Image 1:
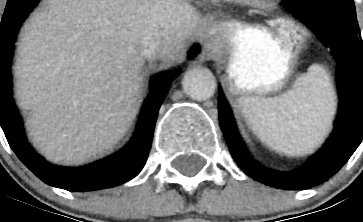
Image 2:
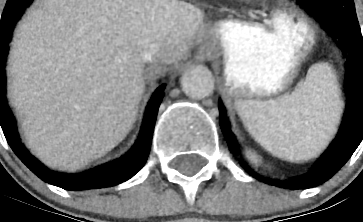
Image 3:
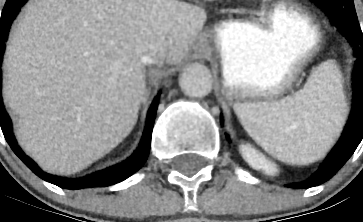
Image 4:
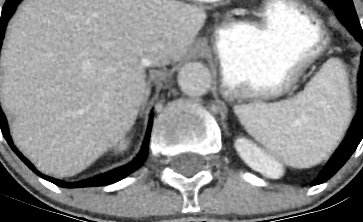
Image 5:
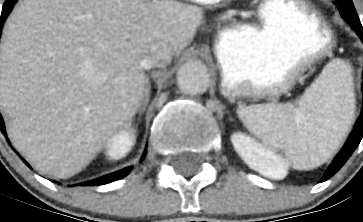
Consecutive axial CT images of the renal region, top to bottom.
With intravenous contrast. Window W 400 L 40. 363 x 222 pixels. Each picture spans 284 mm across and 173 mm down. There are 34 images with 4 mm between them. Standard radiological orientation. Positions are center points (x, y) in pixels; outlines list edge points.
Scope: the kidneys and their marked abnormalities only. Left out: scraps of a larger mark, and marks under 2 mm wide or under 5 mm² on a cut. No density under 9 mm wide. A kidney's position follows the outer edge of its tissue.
Left kidney: first seen on image 2. Right kidney: first seen on image 5. On image 2, left kidney center (253, 157). Images 1 to 5: no focal lesion recorded.
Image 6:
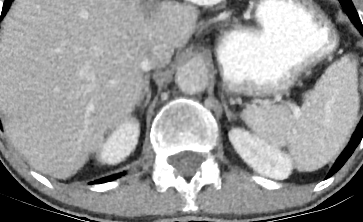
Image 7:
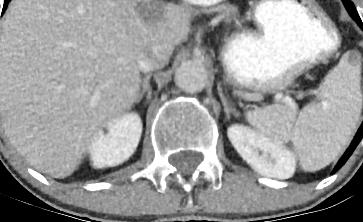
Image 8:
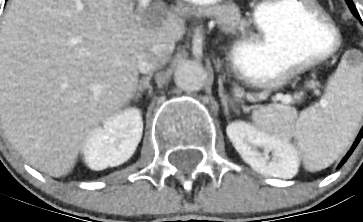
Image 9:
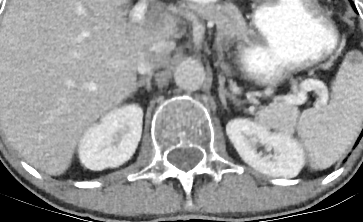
Image 7: right kidney center (117, 140) and left kidney center (261, 153). Images 6 to 9: no focal lesion recorded.
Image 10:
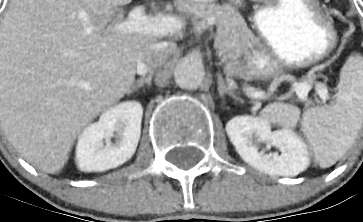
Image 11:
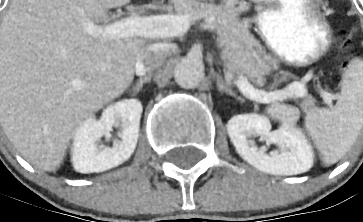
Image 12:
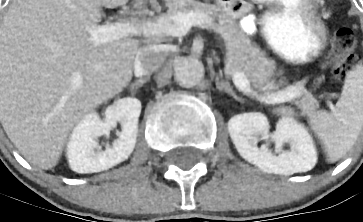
On image 10, right kidney center (109, 137) and left kidney center (267, 147). Images 10 to 12: no focal lesion recorded.
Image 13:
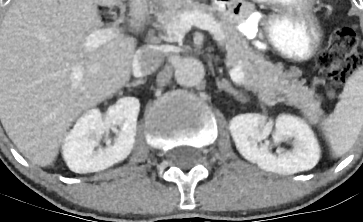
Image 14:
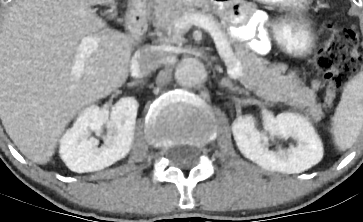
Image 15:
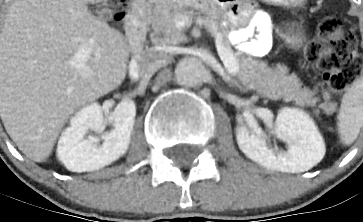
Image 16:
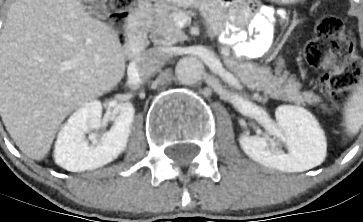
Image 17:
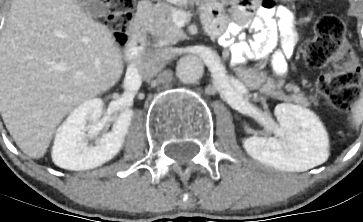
Image 14: right kidney center (99, 135) and left kidney center (278, 142). Images 13 to 17: no focal lesion recorded.
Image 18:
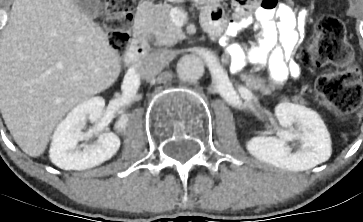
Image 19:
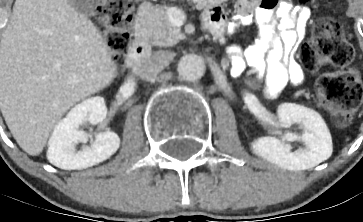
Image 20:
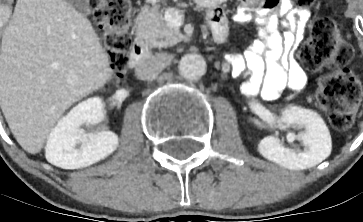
On image 18, left kidney center (289, 136). Images 18 to 20: no focal lesion recorded.
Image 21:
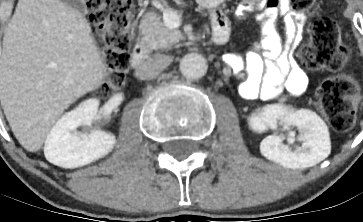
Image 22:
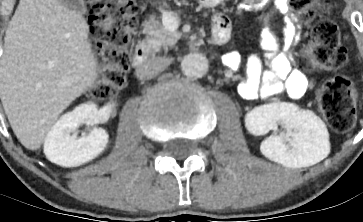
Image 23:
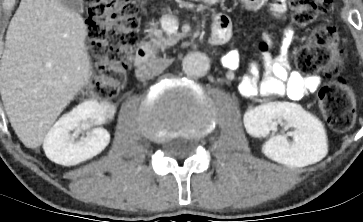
On image 22, right kidney center (76, 134) and left kidney center (288, 135). Images 21 to 23: no focal lesion recorded.
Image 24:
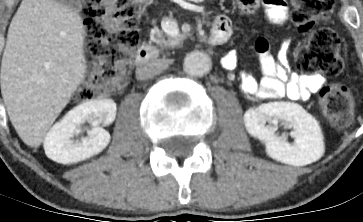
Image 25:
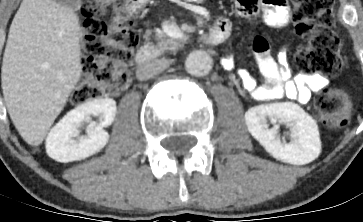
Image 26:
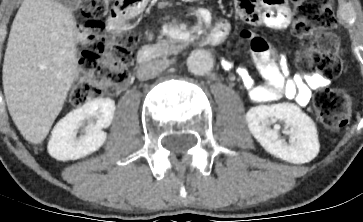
Image 24: right kidney center (80, 131) and left kidney center (283, 133). No focal lesion is marked on images 24 to 26.
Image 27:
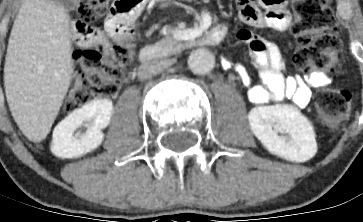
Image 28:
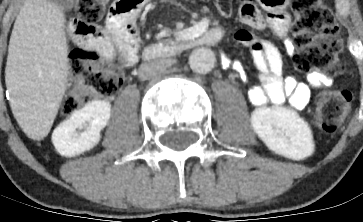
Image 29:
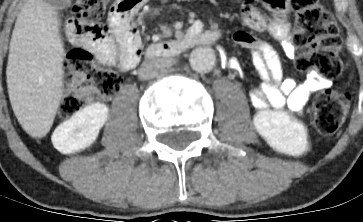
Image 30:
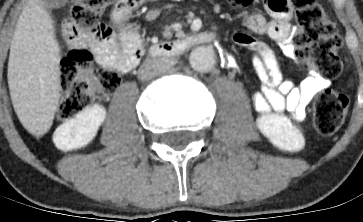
On image 29, right kidney center (80, 128) and left kidney center (282, 132). Images 27 to 30: no focal lesion recorded.
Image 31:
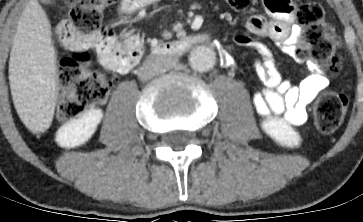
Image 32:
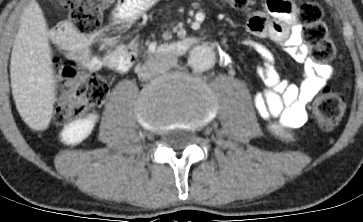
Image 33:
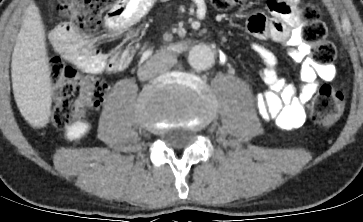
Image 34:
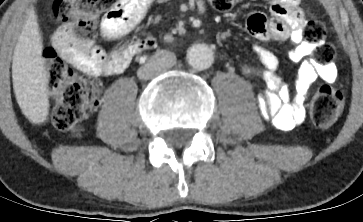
Image 32: right kidney center (80, 129) and left kidney center (281, 132). No focal lesion is marked on images 31 to 34. Left kidney: last seen on image 32. The right kidney ends on image 33.
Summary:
The right kidney measures about 12.5 cm from pole to pole (tissue volume about 170 mL), with no marked focal lesions.
The left kidney measures about 12.5 cm from pole to pole (tissue volume about 180 mL), with no marked focal lesions.